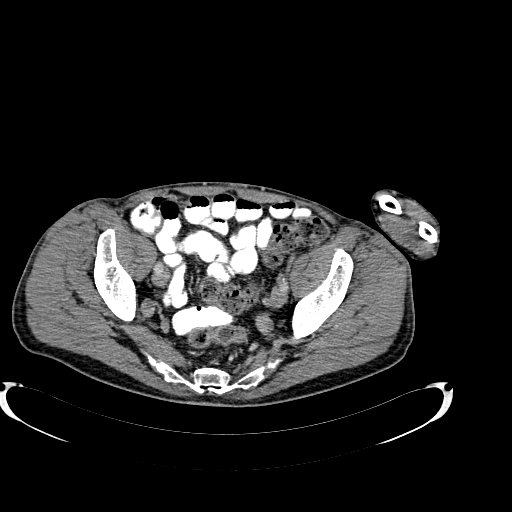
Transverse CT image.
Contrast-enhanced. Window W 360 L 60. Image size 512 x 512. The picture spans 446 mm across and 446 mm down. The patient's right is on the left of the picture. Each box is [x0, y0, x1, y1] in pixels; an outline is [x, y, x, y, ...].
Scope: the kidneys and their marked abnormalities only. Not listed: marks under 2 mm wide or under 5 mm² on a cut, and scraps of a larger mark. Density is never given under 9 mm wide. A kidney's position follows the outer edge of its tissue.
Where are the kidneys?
The slice lies below the level of the kidneys, by roughly 11 cm; no kidney tissue is cut.
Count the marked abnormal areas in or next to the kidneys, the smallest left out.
None.